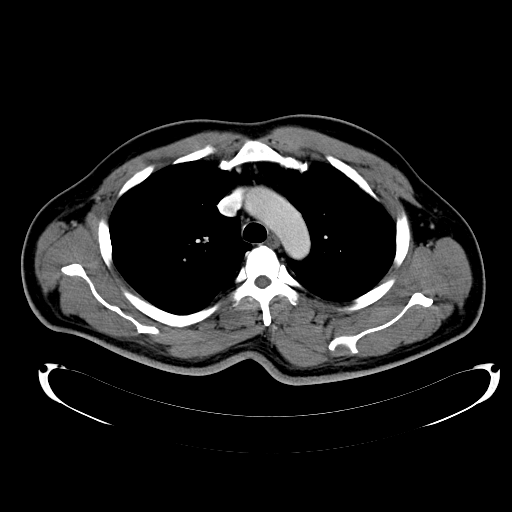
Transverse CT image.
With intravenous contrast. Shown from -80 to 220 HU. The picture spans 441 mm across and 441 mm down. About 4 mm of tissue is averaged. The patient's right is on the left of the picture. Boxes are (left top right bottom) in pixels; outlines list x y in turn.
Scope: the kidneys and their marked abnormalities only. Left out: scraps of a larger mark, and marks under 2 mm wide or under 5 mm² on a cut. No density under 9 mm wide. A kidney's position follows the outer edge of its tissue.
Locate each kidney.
No kidney is on this slice, which lies about 18 cm above the level of the kidneys.
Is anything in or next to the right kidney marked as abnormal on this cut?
No.
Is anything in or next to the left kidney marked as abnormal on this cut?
No.